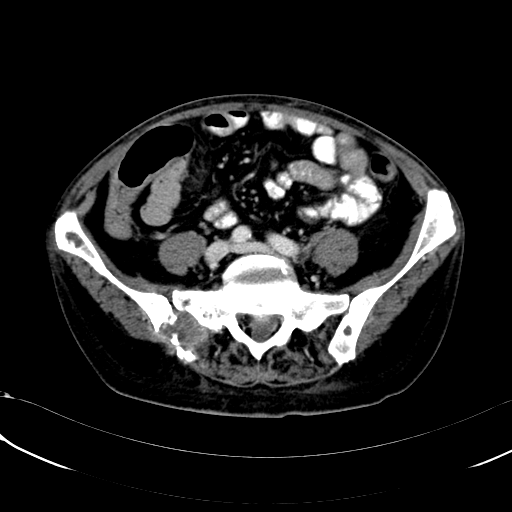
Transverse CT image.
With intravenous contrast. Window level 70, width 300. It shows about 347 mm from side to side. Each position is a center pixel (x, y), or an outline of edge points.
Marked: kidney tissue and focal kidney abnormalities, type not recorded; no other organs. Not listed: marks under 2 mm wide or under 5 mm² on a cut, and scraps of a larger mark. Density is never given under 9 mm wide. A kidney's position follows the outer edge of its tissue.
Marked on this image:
This slice is about 4 cm below the level of the kidneys and shows no kidney.